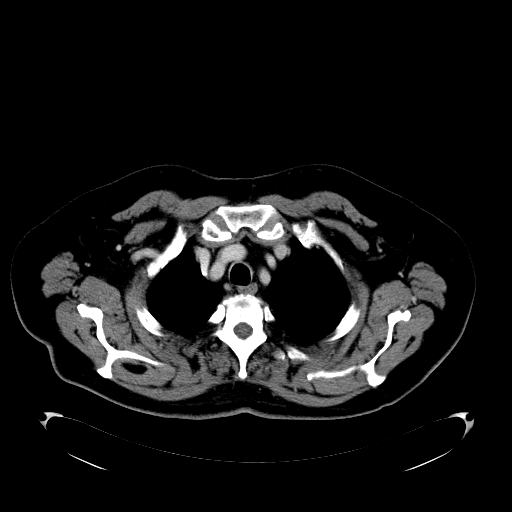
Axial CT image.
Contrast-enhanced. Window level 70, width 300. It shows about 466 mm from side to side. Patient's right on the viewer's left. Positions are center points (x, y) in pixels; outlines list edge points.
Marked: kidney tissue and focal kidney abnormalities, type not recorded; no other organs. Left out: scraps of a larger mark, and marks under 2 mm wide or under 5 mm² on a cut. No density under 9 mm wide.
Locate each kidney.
The slice lies above the level of the kidneys, by roughly 27 cm; no kidney tissue is cut.
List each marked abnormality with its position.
None.